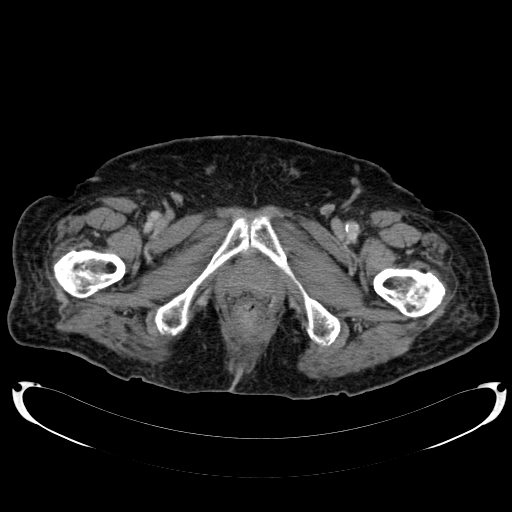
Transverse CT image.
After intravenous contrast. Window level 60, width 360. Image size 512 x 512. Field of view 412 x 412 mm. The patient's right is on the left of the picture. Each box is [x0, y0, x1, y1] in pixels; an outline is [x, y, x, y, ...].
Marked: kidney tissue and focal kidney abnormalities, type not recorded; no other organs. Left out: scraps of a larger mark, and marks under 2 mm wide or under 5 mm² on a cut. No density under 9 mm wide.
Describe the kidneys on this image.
This slice is roughly 20 cm below the level of the kidneys and shows no kidney.